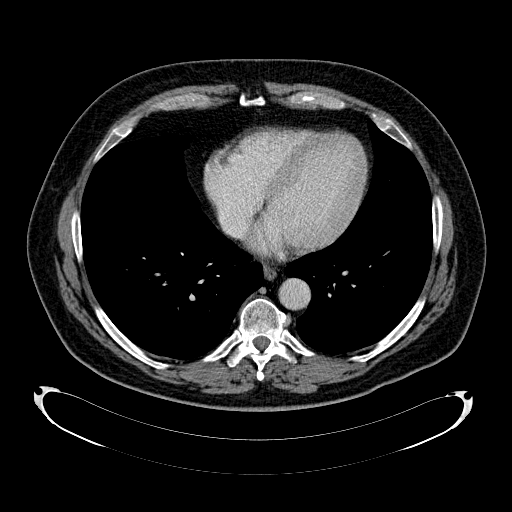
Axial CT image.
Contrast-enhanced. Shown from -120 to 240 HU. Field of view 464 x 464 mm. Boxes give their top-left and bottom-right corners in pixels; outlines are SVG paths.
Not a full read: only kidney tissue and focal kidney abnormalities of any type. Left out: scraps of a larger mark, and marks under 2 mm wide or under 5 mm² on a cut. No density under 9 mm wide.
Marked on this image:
This slice is about 9 cm above the level of the kidneys and shows no kidney.